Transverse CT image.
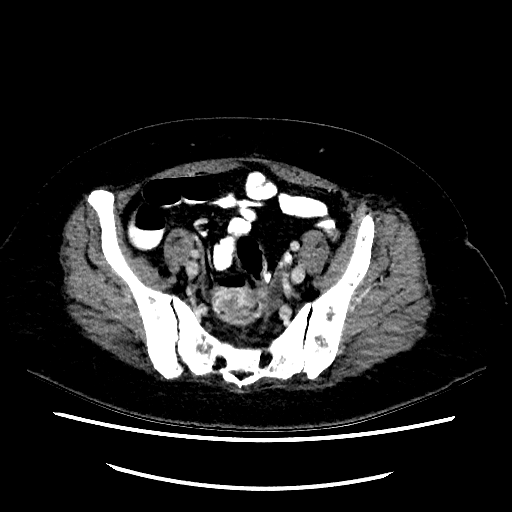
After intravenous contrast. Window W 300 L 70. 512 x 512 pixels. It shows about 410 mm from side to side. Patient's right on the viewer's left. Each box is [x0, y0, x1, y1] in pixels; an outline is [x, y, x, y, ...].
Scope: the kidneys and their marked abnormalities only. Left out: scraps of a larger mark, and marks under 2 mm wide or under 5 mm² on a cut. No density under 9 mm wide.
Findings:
No kidney is on this slice, which lies about 6 cm below the level of the kidneys.